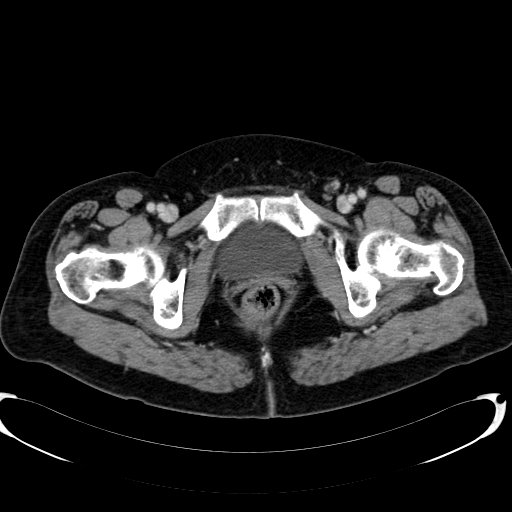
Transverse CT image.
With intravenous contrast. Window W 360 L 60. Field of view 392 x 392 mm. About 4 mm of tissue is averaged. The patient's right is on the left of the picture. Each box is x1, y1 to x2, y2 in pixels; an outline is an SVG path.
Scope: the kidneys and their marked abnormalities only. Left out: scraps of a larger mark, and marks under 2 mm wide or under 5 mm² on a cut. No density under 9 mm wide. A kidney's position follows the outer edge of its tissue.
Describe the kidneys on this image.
No kidney is on this slice, which lies about 18 cm below the level of the kidneys.